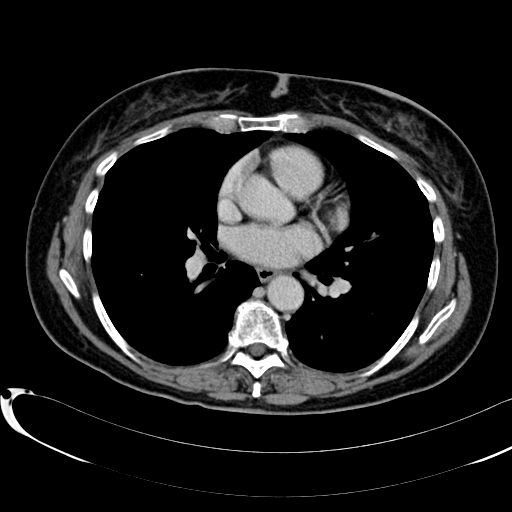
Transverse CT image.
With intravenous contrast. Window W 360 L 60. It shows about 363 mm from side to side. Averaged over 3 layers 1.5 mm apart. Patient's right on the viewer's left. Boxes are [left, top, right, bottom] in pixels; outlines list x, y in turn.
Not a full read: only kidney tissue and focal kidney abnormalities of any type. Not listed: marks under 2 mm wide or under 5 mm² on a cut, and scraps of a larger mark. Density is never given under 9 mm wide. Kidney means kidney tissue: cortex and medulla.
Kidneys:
The slice lies above the level of the kidneys, by roughly 12 cm; no kidney tissue is cut.